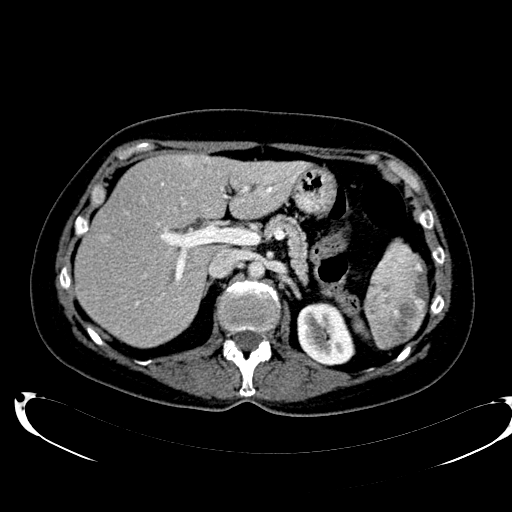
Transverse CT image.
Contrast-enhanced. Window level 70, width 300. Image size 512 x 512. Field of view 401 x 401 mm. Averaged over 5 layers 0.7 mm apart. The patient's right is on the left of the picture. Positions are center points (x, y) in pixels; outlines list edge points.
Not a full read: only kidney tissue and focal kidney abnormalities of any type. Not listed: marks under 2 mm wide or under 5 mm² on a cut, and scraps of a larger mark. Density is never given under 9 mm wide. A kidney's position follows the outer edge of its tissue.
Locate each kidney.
The right kidney is not seen on this cut. Left kidney tissue: outline (310, 305) (329, 305) (336, 308) (349, 333) (350, 338) (352, 340) (352, 345) (354, 347) (354, 353) (349, 360) (338, 365) (325, 365) (317, 362) (319, 361) (311, 357) (301, 347) (298, 341) (298, 316) (303, 309); the slice crosses its upper pole.
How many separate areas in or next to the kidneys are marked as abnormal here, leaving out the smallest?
None.
No focal abnormality is marked in the left kidney on this image.